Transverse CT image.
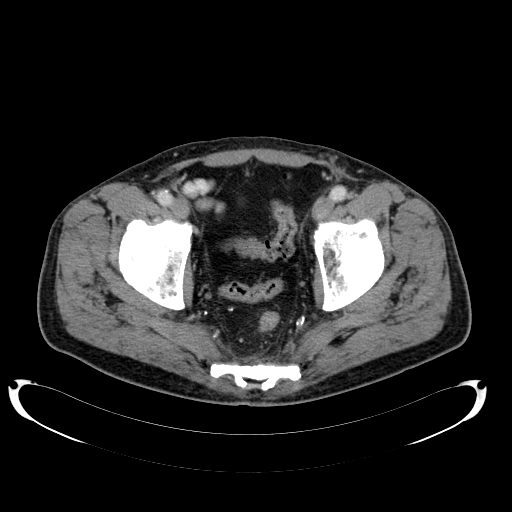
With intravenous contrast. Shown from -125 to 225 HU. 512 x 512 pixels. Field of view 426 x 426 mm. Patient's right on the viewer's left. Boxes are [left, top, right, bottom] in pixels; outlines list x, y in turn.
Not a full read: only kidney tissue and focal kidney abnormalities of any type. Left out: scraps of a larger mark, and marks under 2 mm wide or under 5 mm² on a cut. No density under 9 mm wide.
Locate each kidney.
No kidney is on this slice, which lies roughly 13 cm below the level of the kidneys.
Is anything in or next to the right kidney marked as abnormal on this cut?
No.
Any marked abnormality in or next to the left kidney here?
No.